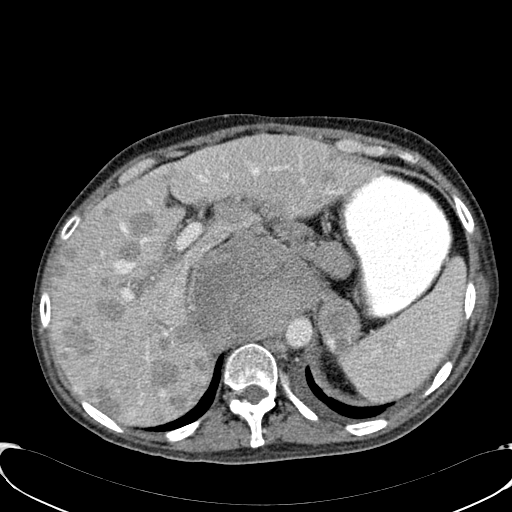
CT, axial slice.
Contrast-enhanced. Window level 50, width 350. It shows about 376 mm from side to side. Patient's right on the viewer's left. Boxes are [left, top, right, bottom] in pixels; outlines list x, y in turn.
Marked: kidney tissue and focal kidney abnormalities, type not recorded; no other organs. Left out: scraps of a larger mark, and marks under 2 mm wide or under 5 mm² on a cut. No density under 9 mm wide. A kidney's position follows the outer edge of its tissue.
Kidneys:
The slice lies above the level of the kidneys, by less than 3 cm; no kidney tissue is cut.